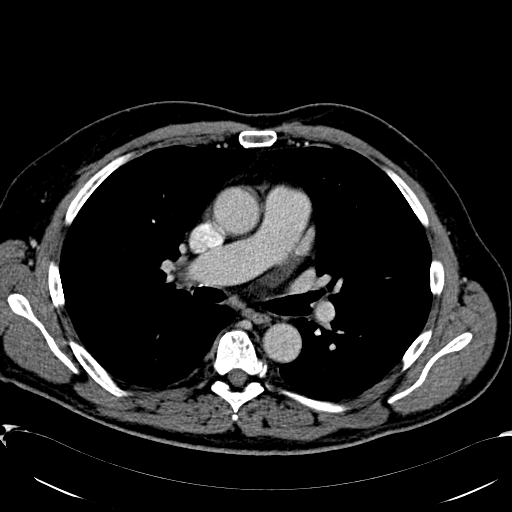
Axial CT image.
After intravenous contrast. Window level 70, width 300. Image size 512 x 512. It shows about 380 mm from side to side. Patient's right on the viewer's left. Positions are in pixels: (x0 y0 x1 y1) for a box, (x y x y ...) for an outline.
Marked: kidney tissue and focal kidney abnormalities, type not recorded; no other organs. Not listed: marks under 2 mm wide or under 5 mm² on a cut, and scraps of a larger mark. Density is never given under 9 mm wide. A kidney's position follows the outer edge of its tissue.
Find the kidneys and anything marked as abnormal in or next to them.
This slice is about 17 cm above the level of the kidney and shows no kidney.